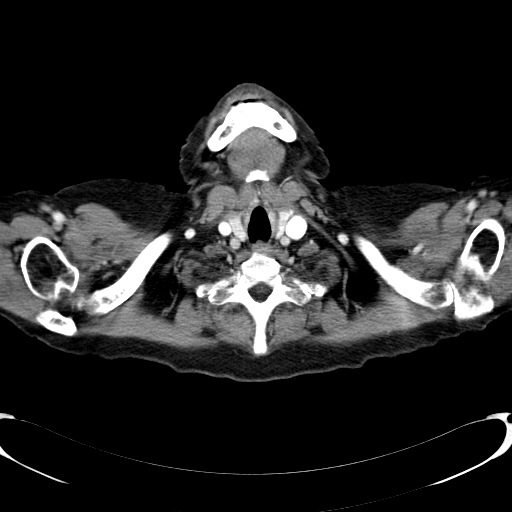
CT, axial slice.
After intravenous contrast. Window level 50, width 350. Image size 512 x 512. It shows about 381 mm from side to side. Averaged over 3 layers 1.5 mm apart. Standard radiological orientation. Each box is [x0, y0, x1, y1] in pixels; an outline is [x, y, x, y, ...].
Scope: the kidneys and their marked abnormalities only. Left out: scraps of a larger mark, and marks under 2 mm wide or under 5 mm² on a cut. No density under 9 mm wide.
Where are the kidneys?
This slice is about 27 cm above the level of the kidney and shows no kidney.
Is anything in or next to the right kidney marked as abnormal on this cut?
No.
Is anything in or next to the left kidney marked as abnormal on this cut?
No.